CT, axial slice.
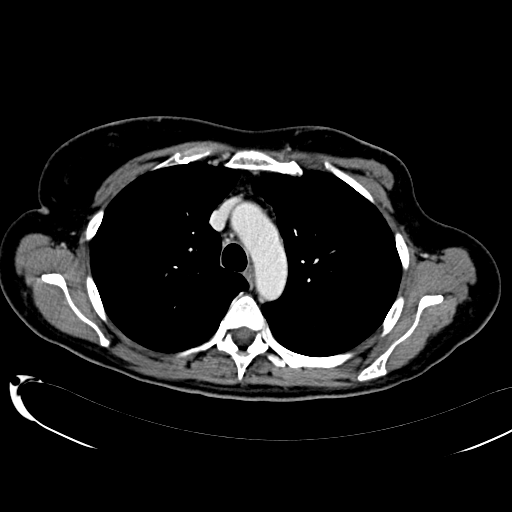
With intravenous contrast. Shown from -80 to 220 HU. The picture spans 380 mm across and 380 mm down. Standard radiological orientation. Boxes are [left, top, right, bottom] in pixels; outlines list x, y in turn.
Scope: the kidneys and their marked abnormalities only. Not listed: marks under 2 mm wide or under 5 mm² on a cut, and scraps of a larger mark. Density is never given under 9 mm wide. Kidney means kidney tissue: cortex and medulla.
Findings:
The slice lies above the level of the kidneys, by about 18 cm; no kidney tissue is cut.